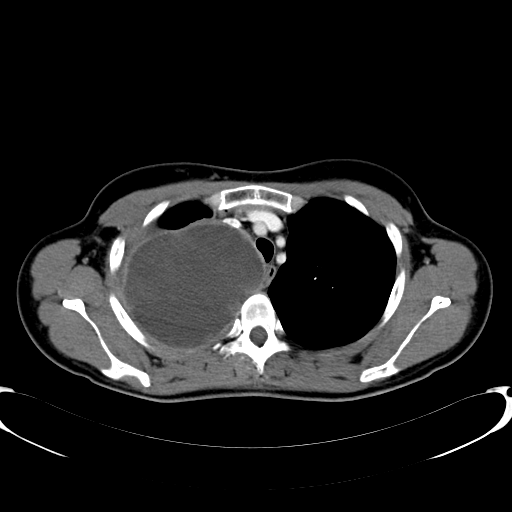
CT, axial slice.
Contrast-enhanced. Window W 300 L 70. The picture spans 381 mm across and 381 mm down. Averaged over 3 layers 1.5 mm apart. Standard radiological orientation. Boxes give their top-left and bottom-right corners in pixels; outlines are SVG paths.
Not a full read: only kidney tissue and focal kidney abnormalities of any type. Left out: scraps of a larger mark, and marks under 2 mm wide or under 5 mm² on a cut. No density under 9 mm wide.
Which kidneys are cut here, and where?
The slice lies above the level of the kidneys, by about 20 cm; no kidney tissue is cut.
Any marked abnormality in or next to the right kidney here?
No.
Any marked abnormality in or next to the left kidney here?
No.